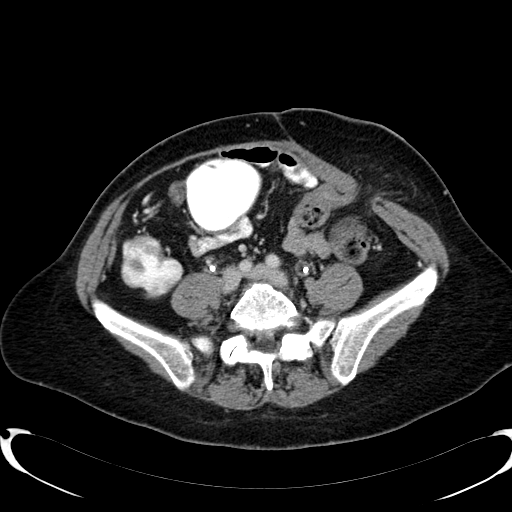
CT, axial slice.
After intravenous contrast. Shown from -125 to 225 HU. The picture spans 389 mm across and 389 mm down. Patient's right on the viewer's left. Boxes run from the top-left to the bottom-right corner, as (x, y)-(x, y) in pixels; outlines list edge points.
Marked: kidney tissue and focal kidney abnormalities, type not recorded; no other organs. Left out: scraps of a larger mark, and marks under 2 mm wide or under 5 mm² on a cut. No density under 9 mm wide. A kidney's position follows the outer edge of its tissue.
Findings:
The slice lies below the level of the kidneys, by roughly 6 cm; no kidney tissue is cut.